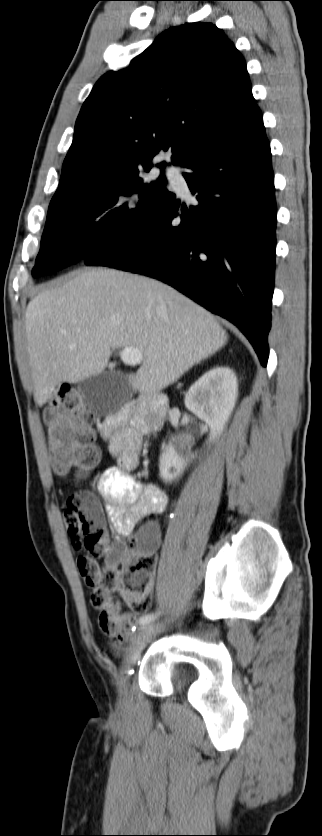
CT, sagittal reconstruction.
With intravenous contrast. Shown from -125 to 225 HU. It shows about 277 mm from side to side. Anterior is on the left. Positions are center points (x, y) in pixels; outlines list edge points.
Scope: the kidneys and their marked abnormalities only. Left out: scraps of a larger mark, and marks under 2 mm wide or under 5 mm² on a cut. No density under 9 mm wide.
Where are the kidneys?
Right kidney tissue: in two parts, outline (181, 434) (191, 434) (193, 437) (193, 445) (189, 461) (185, 469) (179, 476) (171, 481) (165, 481) (162, 479) (160, 471) (160, 464) (164, 448) (170, 439) (175, 443) (183, 442) (184, 442) (180, 439) and outline (215, 366) (228, 367) (234, 372) (237, 380) (237, 393) (235, 405) (228, 422) (224, 429) (221, 431) (219, 436) (212, 440) (210, 437) (210, 432) (205, 427) (204, 423) (193, 416) (186, 408) (185, 395) (193, 383).
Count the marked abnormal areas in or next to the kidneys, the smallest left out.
Two.
- Focal abnormality of the right kidney, lower third, 7 x 6 mm, at center (172, 470).
- The right kidney has a focal abnormality of 11 x 8 mm, anterior part, at center (178, 438).